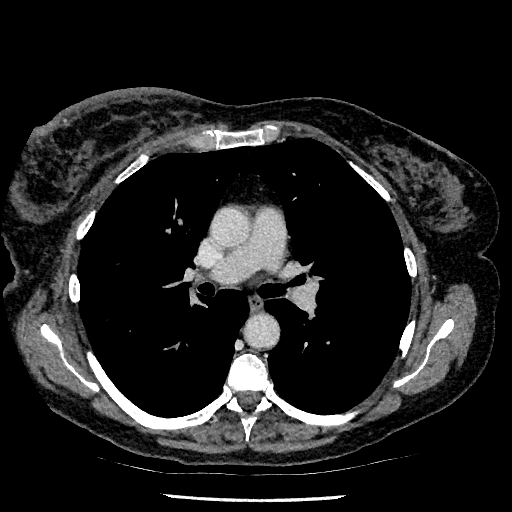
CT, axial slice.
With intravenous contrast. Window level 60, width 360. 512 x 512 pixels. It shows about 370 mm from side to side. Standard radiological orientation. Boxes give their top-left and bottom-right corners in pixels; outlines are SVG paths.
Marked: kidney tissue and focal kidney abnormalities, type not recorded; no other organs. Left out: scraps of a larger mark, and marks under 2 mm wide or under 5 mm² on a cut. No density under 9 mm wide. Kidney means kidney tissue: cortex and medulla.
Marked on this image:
This slice is about 15 cm above the level of the kidneys and shows no kidney.